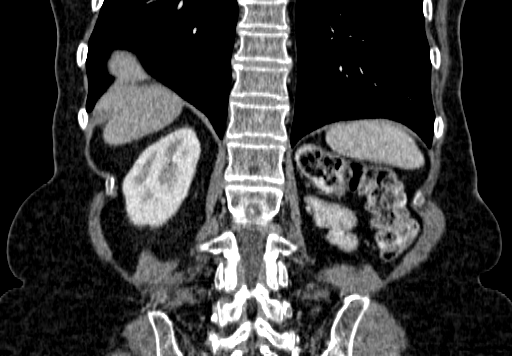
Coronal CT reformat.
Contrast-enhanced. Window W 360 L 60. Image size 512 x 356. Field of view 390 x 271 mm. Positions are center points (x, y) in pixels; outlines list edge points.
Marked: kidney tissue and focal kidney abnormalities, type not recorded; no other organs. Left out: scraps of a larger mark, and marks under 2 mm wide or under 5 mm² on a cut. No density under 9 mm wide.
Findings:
Right kidney tissue: outline (184, 127) (191, 128) (193, 130) (197, 136) (197, 139) (200, 142) (201, 148) (200, 159) (198, 161) (192, 183) (189, 186) (185, 199) (176, 213) (163, 226) (159, 228) (151, 228) (148, 226) (137, 226) (133, 224) (130, 220) (129, 214) (126, 209) (126, 198) (123, 192) (123, 182) (127, 174) (133, 165) (137, 162) (139, 156) (151, 144) (154, 144) (163, 136). The left kidney is not seen on this cut.
No focal lesion is recorded in the right kidney on this cut.